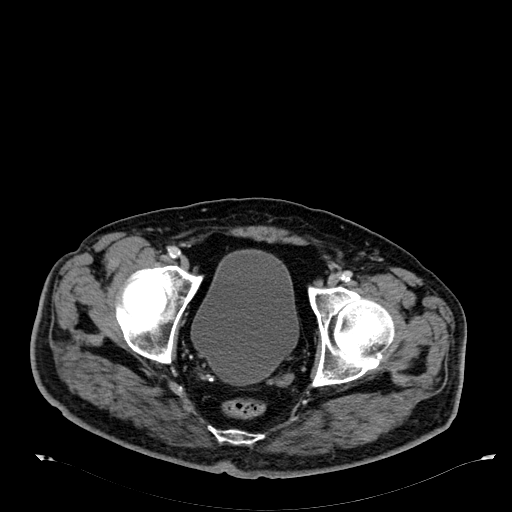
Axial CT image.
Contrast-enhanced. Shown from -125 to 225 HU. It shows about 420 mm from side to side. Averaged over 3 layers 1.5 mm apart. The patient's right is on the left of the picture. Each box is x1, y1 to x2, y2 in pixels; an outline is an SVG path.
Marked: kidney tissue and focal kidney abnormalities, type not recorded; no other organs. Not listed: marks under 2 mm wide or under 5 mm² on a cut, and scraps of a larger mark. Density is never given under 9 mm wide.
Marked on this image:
The slice lies below the level of the kidneys, by roughly 18 cm; no kidney tissue is cut.